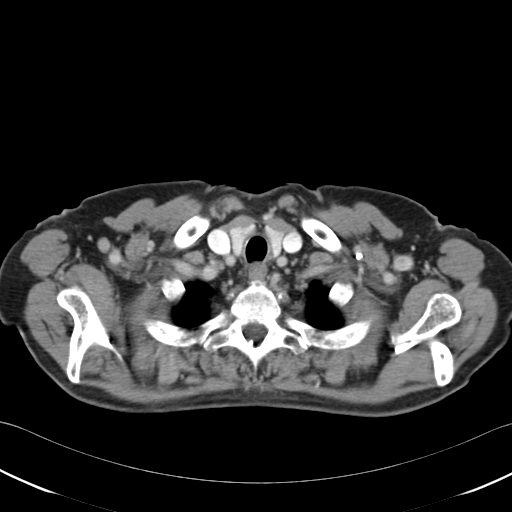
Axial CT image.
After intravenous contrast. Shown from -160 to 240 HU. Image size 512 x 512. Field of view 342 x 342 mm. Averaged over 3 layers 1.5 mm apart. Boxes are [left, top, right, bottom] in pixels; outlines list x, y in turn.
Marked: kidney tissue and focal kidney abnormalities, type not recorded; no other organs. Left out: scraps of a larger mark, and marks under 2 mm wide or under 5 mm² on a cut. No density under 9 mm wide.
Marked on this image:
No kidney is on this slice, which lies about 26 cm above the level of the kidneys.